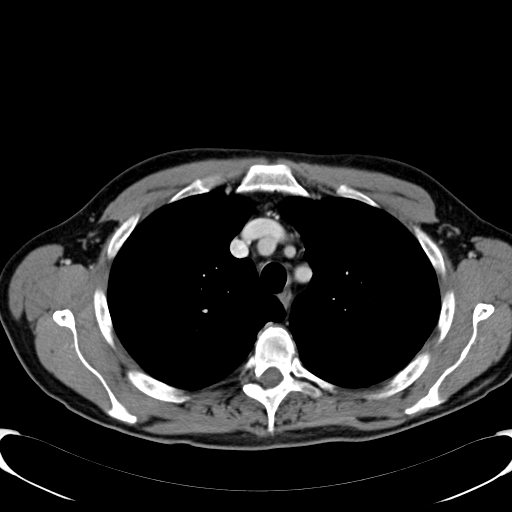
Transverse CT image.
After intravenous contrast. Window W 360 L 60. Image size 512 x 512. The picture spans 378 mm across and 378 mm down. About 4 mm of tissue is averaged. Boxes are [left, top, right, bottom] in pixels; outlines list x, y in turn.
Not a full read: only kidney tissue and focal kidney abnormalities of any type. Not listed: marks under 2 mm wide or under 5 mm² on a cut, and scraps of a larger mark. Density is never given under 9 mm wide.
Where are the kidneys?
This slice is about 23 cm above the level of the kidney and shows no kidney.
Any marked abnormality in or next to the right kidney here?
No.
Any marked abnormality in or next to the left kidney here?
No.